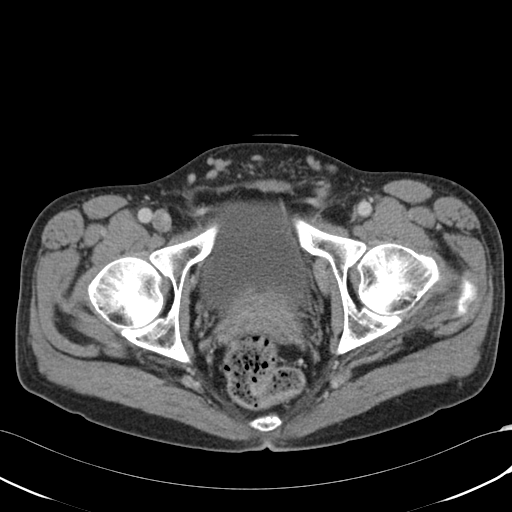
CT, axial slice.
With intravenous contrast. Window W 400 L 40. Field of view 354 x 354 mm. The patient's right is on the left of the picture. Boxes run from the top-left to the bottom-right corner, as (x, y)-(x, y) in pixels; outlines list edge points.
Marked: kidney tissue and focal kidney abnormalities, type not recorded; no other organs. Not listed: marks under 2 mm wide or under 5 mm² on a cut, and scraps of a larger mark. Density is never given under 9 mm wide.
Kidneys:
No kidney is on this slice, which lies roughly 17 cm below the level of the kidneys.